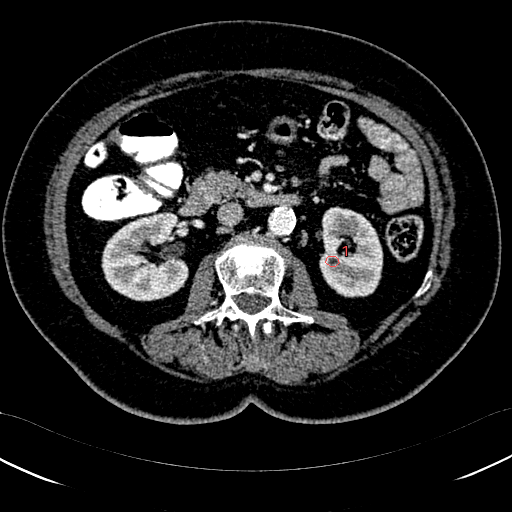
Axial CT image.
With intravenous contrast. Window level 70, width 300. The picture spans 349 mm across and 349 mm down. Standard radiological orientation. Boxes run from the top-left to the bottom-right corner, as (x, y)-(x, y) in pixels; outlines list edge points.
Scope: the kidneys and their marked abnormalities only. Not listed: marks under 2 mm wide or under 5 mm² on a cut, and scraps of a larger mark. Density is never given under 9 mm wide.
Right kidney (100, 211)-(190, 303), at the level of its middle third. Left kidney (318, 204)-(385, 300).
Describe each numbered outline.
1. Focal lesion of the left kidney, medial part, 0.7 x 0.5 cm.